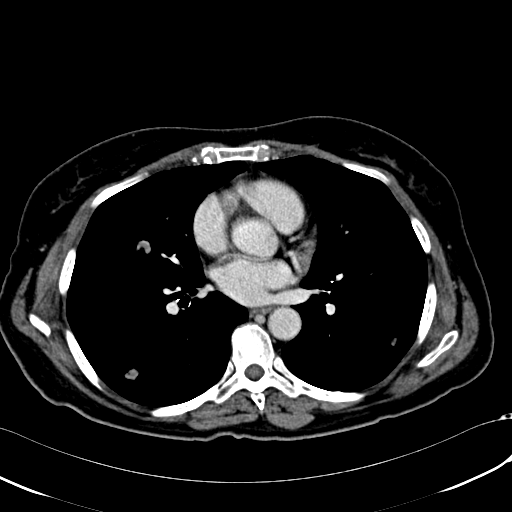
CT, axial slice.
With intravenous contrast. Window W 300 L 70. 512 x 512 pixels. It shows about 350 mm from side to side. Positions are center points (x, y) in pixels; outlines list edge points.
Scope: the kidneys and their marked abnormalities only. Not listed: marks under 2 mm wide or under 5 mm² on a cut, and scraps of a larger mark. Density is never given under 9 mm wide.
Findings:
The slice lies above the level of the kidneys, by about 13 cm; no kidney tissue is cut.